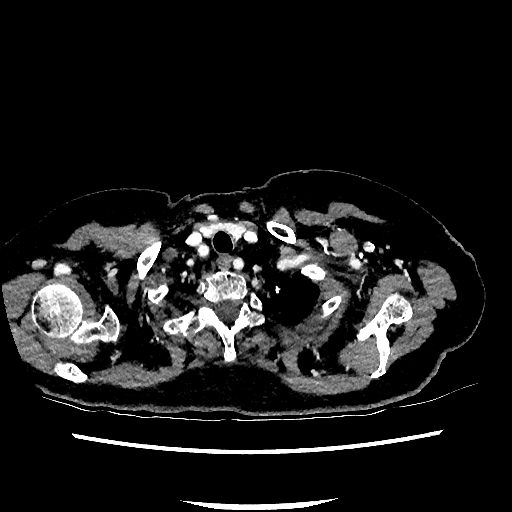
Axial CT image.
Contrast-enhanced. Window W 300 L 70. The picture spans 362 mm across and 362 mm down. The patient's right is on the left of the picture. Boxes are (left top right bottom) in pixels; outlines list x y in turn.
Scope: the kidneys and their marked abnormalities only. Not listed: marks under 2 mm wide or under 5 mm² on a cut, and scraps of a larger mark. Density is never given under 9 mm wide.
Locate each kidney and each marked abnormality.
This slice is about 26 cm above the level of the kidneys and shows no kidney.